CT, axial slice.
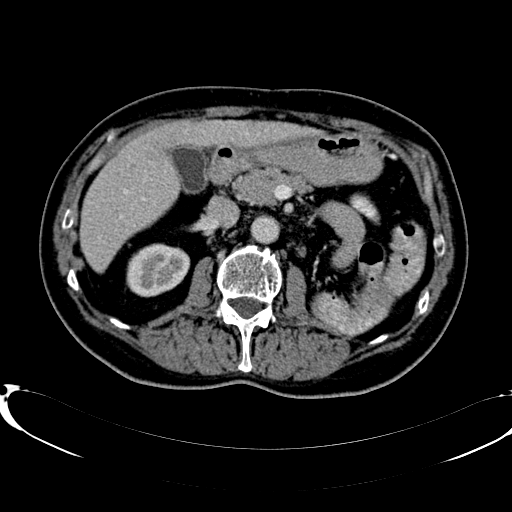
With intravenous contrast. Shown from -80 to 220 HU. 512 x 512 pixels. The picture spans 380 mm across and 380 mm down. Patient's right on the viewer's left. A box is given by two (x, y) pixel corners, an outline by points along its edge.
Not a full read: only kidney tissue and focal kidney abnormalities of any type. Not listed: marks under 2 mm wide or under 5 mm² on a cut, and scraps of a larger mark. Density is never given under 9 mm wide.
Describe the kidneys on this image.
The right renal parenchyma is at (126, 242)-(192, 299), at the level of its upper pole. No left kidney on this image.
No focal abnormality is marked in the right kidney on this image.